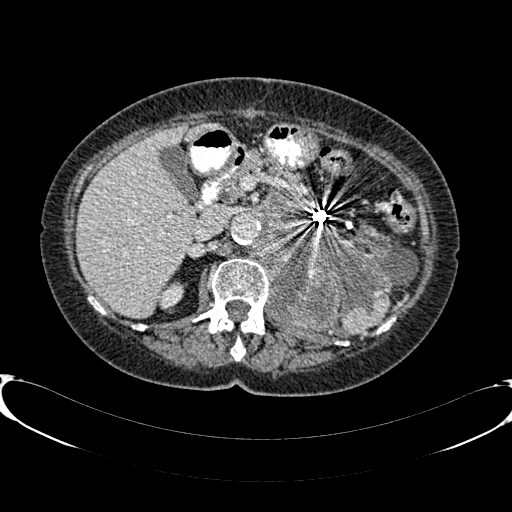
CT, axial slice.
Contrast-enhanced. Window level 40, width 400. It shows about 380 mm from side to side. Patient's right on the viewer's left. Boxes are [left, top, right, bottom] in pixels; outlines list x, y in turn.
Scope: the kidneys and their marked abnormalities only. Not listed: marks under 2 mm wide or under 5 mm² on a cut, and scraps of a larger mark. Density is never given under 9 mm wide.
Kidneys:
Right kidney [158, 280, 187, 312]; the slice crosses its upper pole. The left kidney is not seen on this cut.
No lesion is recorded in the right kidney on this cut.